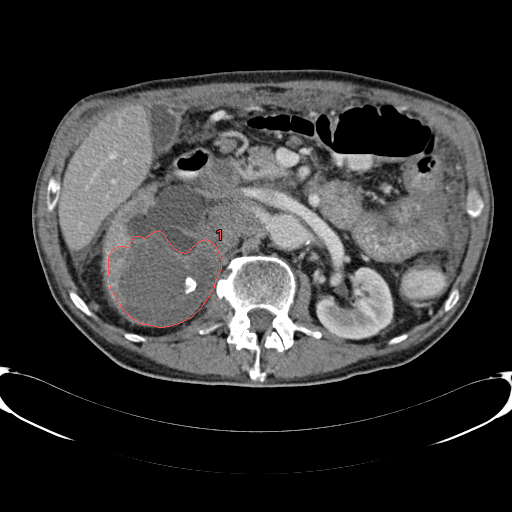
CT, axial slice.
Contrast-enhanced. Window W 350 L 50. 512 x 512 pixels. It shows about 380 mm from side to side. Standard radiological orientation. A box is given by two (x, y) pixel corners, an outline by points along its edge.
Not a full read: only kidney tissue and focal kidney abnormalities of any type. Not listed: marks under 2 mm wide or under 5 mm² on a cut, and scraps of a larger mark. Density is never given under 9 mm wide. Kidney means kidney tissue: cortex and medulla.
Right kidney tissue: outline (147, 187) (153, 188) (155, 190) (154, 205) (145, 215) (138, 217) (132, 222) (130, 226) (130, 231) (133, 237) (131, 247) (129, 249) (119, 248) (115, 250) (110, 258) (110, 275) (112, 288) (121, 302) (122, 306) (131, 316) (139, 322) (134, 323) (119, 311) (110, 300) (105, 290) (103, 278) (103, 243) (110, 222) (120, 207) (128, 202) (140, 190) (145, 189). Left kidney tissue: (315, 265)-(395, 342), cut through its interpolar region.
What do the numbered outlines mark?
1. 8.3 x 6.9 cm abnormality of the right kidney, average density 35 HU, darker than the nearby kidney tissue (about 70 HU), partly over 300 HU.